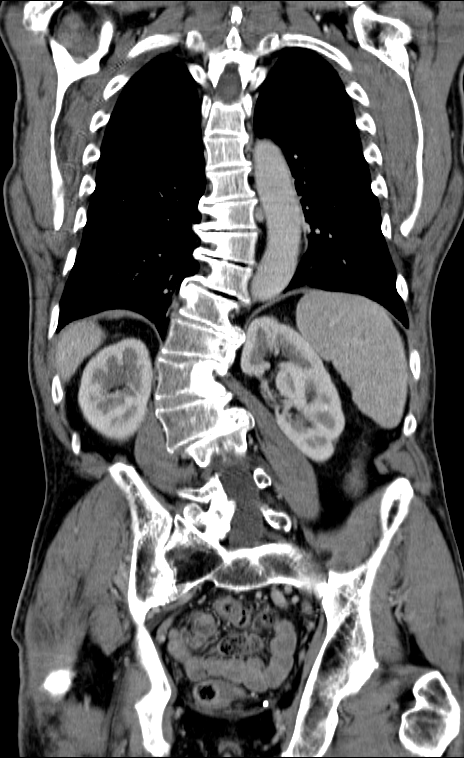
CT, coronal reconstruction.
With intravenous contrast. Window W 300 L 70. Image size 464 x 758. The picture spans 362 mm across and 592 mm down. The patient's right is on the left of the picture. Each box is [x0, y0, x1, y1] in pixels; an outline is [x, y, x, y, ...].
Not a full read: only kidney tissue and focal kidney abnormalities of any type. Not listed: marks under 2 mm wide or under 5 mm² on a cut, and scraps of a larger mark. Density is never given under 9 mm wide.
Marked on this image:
Right kidney tissue: [76, 334, 155, 443]. The left renal parenchyma is at [239, 315, 347, 465].
No focal abnormality is recorded in either kidney on this cut.